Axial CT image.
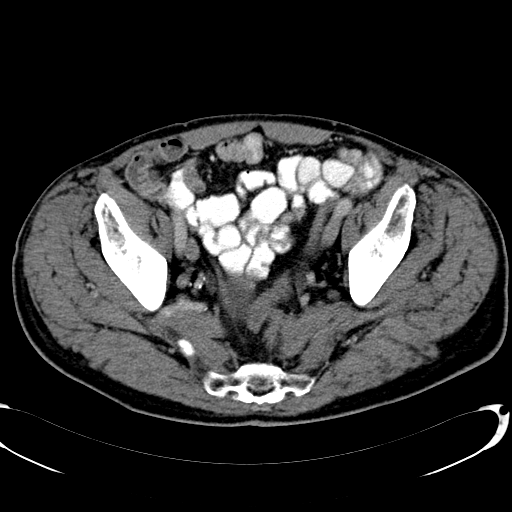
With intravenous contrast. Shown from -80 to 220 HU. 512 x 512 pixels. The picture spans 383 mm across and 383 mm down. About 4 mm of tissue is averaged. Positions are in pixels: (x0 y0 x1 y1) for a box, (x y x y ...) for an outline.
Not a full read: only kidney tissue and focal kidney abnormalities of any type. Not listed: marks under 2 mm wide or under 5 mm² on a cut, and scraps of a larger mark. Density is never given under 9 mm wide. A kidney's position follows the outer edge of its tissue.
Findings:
No kidney is on this slice, which lies about 6 cm below the level of the kidneys.